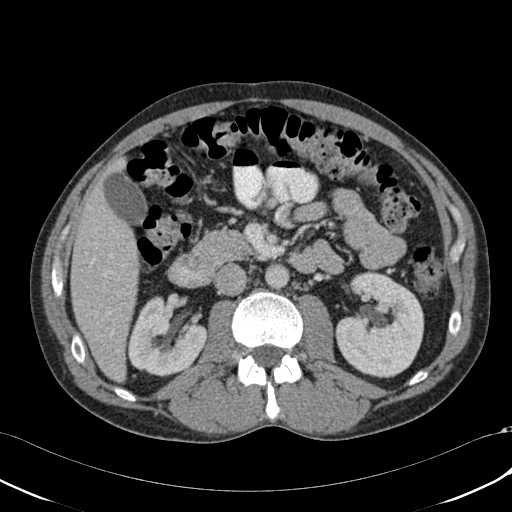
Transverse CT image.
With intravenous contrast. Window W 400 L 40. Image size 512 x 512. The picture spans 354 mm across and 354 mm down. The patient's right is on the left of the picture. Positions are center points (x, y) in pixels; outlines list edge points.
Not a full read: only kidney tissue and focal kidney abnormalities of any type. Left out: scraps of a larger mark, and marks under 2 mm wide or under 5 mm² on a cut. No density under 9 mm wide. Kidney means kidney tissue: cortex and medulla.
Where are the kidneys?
Right kidney tissue: outline (155, 297) (163, 298) (163, 310) (161, 313) (166, 318) (169, 325) (166, 334) (150, 337) (150, 349) (152, 351) (157, 350) (165, 354) (173, 351) (176, 347) (177, 342) (183, 340) (186, 337) (188, 330) (193, 326) (199, 326) (207, 332) (206, 342) (204, 342) (203, 346) (191, 364) (186, 368) (180, 371) (173, 372) (169, 375) (156, 375) (151, 373) (147, 369) (137, 368) (133, 365) (129, 356) (130, 339) (133, 334) (140, 313) (149, 301), cut through its interpolar region. Left kidney tissue: outline (365, 273) (376, 273) (383, 275) (393, 280) (413, 294) (420, 303) (422, 316) (425, 321) (421, 343) (414, 359) (410, 365) (401, 373) (392, 377) (373, 377) (351, 366) (341, 353) (336, 339) (336, 328) (338, 323) (344, 317) (357, 318) (364, 324) (365, 329) (371, 333) (373, 331) (386, 330) (390, 328) (393, 323) (393, 317) (395, 313) (395, 308) (393, 306) (385, 303) (382, 299) (373, 298) (367, 293) (357, 291) (353, 288) (353, 279) (356, 276); the slice crosses its interpolar region.
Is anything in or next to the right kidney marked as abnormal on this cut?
No. The right kidney shows no marked focal abnormality here.
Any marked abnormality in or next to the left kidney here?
No. No focal abnormality is recorded in the left kidney on this cut.